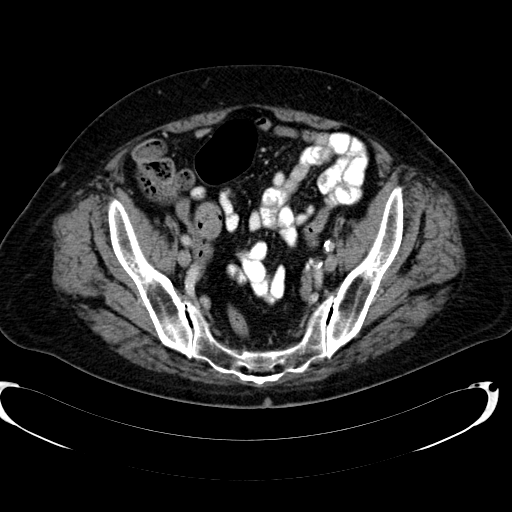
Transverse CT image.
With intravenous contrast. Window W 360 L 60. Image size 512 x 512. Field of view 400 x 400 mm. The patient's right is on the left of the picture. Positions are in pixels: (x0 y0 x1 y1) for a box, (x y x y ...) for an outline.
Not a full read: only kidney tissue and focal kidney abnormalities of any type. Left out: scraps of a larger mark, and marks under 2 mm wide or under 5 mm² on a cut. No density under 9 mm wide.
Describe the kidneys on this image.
This slice is roughly 7 cm below the level of the kidneys and shows no kidney.